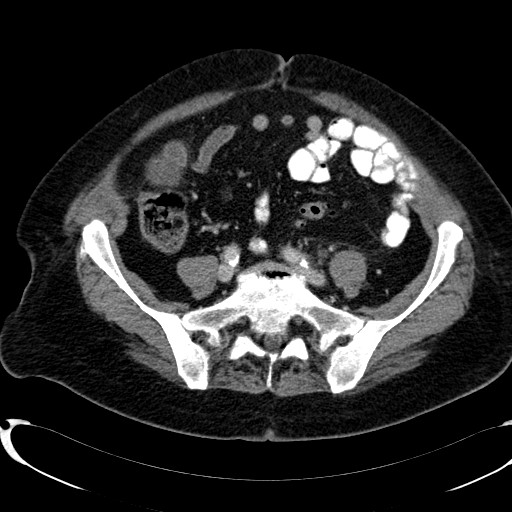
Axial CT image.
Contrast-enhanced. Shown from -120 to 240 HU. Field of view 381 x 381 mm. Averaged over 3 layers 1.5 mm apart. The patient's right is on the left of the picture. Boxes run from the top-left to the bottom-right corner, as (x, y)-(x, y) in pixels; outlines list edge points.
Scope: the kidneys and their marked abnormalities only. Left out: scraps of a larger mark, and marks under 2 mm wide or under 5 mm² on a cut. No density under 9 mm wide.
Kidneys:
The slice lies below the level of the kidneys, by about 4 cm; no kidney tissue is cut.